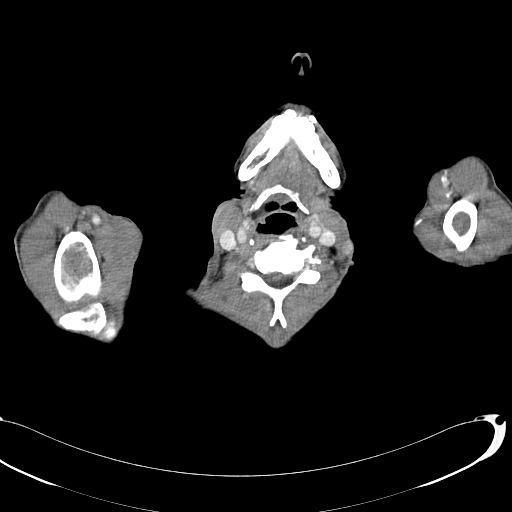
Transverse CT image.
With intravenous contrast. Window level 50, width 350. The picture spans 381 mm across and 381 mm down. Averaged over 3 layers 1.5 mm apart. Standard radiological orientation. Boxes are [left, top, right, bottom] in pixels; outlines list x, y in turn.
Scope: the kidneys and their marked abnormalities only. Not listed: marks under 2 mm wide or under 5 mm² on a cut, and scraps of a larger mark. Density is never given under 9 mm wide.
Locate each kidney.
This slice is roughly 37 cm above the level of the kidney and shows no kidney.
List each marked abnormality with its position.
None.